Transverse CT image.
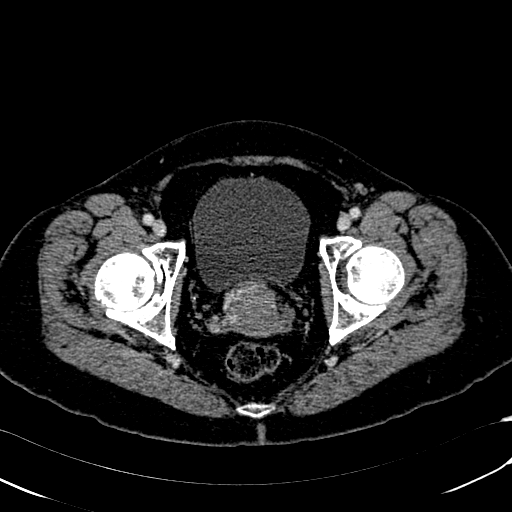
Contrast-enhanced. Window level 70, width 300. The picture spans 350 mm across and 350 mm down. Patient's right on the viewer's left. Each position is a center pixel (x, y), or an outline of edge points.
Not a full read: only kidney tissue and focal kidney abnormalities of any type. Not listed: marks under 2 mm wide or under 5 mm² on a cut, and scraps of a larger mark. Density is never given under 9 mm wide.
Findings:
The slice lies below the level of the kidneys, by roughly 15 cm; no kidney tissue is cut.